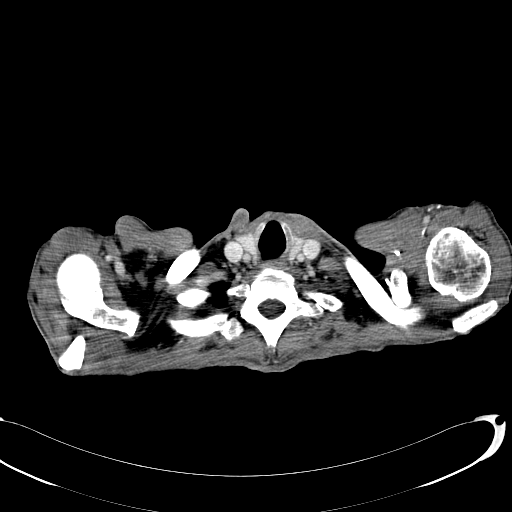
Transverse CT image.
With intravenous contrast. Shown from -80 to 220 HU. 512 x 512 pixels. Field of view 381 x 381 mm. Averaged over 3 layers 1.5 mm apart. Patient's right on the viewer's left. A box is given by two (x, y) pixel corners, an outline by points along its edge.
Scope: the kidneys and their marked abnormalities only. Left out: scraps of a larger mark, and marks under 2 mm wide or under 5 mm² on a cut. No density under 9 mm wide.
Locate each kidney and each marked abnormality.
The slice lies above the level of the kidney, by about 33 cm; no kidney tissue is cut.